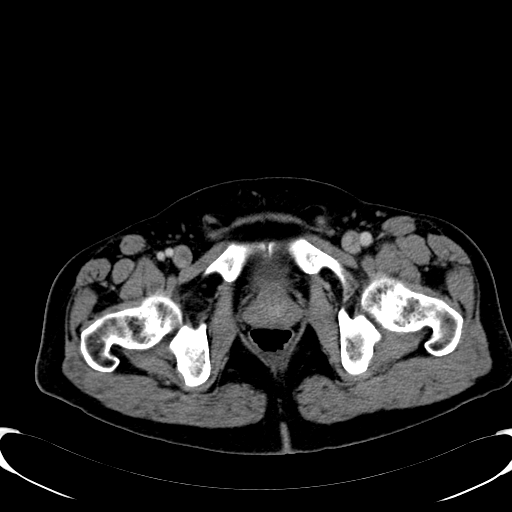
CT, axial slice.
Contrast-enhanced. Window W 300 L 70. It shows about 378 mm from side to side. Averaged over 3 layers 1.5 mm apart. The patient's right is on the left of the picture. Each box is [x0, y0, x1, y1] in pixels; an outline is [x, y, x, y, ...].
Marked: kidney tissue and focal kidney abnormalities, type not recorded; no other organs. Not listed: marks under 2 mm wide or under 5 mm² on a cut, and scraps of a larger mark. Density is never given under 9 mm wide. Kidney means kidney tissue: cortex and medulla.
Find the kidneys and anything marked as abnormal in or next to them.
The slice lies below the level of the kidney, by roughly 16 cm; no kidney tissue is cut.